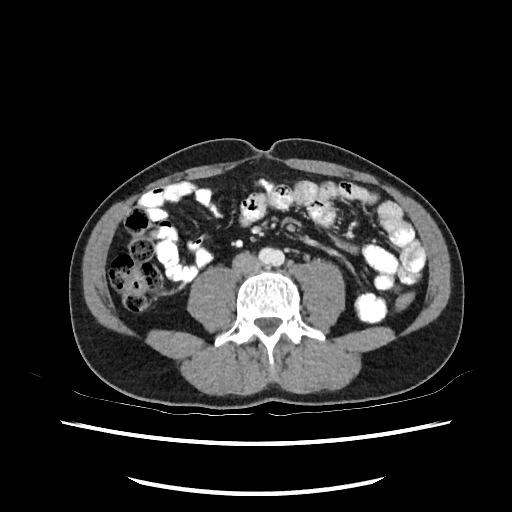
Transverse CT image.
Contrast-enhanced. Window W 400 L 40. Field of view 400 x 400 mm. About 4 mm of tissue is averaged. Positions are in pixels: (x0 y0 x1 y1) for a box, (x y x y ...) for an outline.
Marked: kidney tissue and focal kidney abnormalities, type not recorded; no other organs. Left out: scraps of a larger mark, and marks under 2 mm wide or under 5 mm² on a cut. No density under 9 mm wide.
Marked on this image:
The slice lies below the level of the kidneys, by less than 3 cm; no kidney tissue is cut.